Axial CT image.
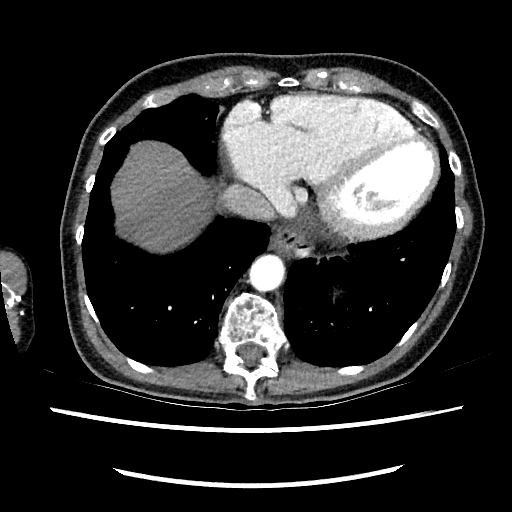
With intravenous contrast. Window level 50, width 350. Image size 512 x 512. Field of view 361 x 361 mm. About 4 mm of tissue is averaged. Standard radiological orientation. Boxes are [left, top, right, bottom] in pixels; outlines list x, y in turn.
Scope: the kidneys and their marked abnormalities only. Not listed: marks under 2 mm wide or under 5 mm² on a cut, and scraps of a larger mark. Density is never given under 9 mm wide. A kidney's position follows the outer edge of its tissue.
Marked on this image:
This slice is less than 3 cm above the level of the kidneys and shows no kidney.